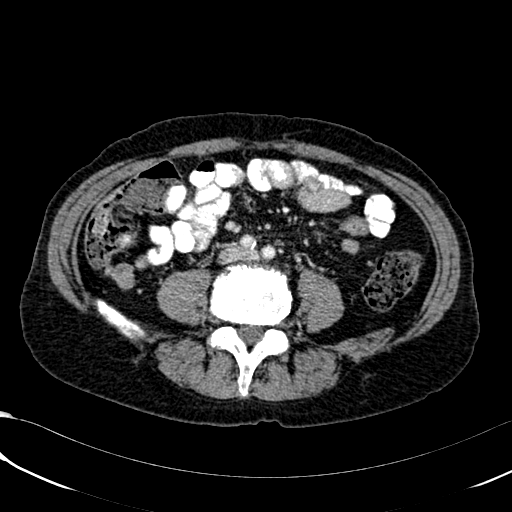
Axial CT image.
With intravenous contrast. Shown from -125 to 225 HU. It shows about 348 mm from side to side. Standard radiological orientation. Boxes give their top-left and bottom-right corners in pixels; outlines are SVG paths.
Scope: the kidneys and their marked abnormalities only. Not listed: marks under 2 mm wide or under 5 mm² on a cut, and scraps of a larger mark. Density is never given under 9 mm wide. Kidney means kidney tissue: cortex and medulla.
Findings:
The slice lies below the level of the kidneys, by less than 3 cm; no kidney tissue is cut.